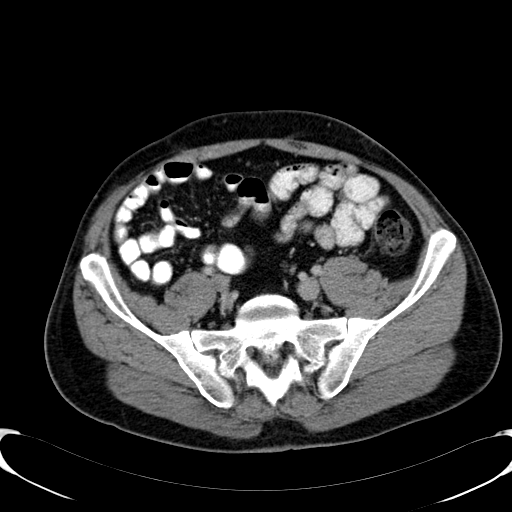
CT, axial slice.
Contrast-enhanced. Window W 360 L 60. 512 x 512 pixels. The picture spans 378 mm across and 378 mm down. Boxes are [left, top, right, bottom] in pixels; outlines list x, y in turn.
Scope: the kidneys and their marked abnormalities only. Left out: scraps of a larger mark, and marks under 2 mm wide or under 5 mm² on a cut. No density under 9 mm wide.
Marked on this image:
The slice lies below the level of the kidney, by about 6 cm; no kidney tissue is cut.